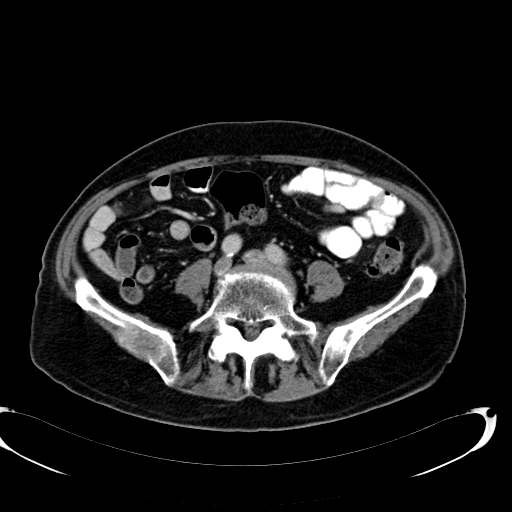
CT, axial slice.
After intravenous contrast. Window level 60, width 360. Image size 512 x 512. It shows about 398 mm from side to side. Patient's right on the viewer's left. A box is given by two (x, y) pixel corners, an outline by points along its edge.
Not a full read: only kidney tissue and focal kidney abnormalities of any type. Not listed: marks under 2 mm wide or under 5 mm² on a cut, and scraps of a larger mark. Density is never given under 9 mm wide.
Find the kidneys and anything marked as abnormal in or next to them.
The slice lies below the level of the kidneys, by about 6 cm; no kidney tissue is cut.